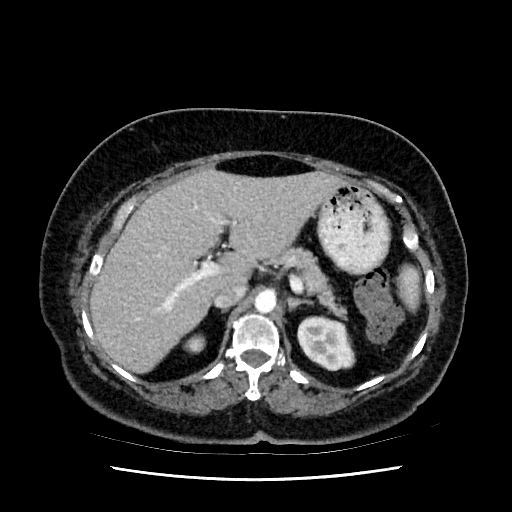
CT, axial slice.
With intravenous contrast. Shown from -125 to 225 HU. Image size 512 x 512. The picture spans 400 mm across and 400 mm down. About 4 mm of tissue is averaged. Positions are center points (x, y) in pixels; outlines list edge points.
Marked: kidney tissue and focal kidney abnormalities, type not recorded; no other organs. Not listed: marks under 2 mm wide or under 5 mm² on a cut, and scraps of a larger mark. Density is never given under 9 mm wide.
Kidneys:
Right kidney tissue: outline (193, 338) (201, 338) (204, 340) (204, 346) (202, 347) (201, 351) (193, 352) (187, 347) (189, 340); the slice crosses its upper pole. Left kidney tissue: outline (310, 317) (323, 317) (327, 320) (337, 321) (338, 323) (344, 326) (344, 328) (346, 329) (349, 346) (351, 347) (353, 352) (353, 364) (351, 366) (341, 367) (338, 370) (329, 370) (312, 361) (306, 355) (301, 347) (300, 341) (298, 340) (298, 329) (300, 328) (302, 321) (309, 319), at the level of its upper pole.
No focal abnormality is marked in either kidney on this image.